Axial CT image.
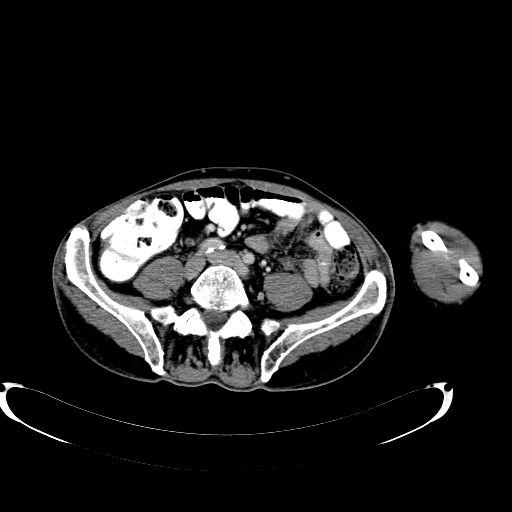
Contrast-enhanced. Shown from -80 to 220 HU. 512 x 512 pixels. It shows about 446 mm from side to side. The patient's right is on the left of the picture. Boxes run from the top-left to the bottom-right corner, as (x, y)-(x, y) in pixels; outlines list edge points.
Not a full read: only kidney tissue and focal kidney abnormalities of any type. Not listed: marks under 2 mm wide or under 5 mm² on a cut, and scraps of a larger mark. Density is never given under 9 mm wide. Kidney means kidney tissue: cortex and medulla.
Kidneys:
This slice is about 4 cm below the level of the kidneys and shows no kidney.